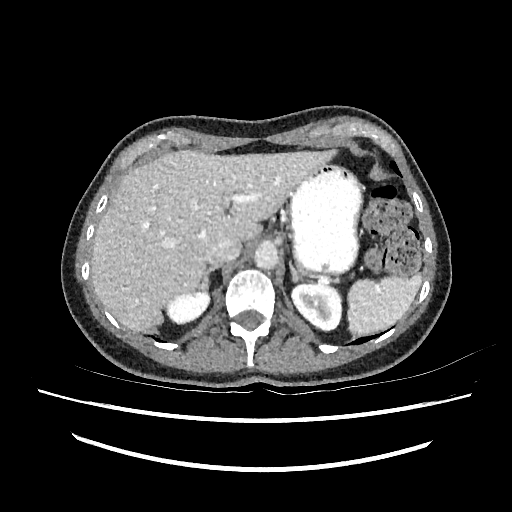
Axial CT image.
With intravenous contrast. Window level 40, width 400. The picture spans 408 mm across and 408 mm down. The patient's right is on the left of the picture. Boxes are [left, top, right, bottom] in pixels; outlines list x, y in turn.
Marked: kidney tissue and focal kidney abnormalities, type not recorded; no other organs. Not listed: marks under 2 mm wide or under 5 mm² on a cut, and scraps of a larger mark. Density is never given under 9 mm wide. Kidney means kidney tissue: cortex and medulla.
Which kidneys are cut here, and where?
Right kidney tissue: [166, 289, 213, 325], at the level of its upper pole. Left kidney tissue: [289, 283, 345, 333], at the level of its upper pole.
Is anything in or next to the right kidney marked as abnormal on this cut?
No. The right kidney shows no marked focal abnormality here.
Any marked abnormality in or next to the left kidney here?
No. No focal abnormality is recorded in the left kidney on this cut.